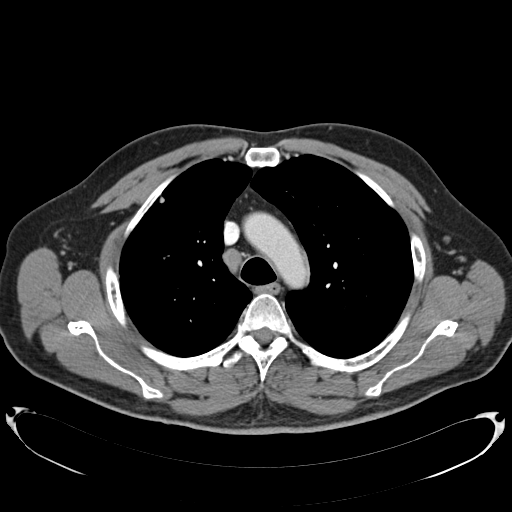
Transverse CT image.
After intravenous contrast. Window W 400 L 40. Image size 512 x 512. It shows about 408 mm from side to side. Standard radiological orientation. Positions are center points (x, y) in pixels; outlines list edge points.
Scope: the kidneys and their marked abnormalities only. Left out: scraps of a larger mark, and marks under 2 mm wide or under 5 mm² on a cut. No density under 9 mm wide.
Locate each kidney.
This slice is roughly 23 cm above the level of the kidneys and shows no kidney.
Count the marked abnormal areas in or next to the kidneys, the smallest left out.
None.